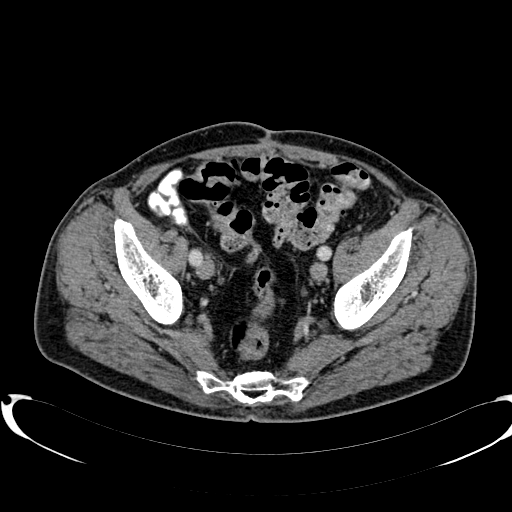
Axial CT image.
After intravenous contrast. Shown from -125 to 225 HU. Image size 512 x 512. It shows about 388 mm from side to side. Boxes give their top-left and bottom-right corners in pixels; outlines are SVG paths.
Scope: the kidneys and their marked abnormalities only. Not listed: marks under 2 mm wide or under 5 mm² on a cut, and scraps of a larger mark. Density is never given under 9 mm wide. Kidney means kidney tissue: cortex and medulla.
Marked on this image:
No kidney is on this slice, which lies roughly 10 cm below the level of the kidneys.